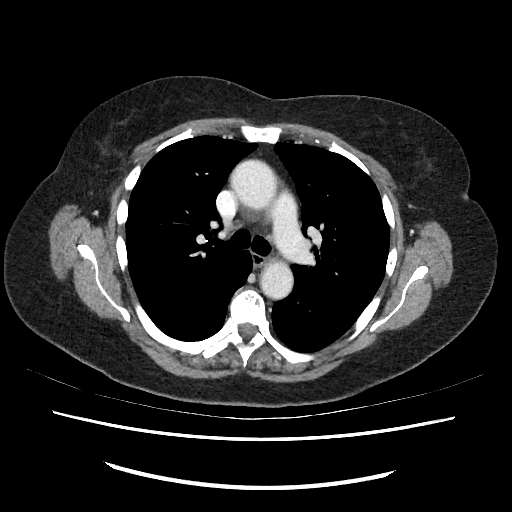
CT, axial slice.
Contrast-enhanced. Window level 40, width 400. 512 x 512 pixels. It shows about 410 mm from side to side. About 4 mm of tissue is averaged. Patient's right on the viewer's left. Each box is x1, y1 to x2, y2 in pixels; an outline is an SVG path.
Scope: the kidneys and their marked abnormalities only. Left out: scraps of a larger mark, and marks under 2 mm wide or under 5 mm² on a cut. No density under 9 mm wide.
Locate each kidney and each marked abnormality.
This slice is about 15 cm above the level of the kidneys and shows no kidney.